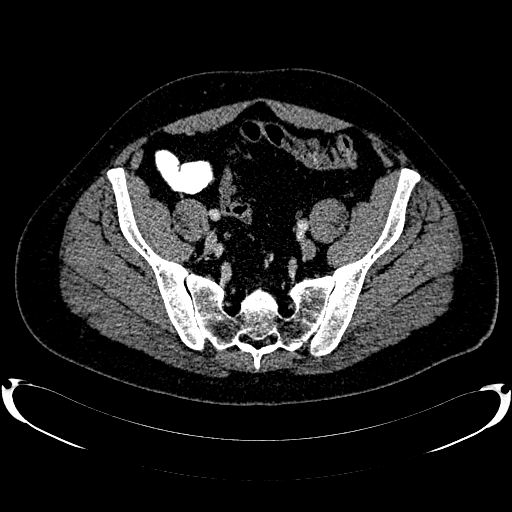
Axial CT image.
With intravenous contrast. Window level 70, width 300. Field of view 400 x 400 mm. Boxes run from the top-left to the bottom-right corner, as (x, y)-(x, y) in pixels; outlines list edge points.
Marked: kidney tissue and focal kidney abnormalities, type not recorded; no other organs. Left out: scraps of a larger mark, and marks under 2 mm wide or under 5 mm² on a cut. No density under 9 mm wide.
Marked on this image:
This slice is about 11 cm below the level of the kidneys and shows no kidney.